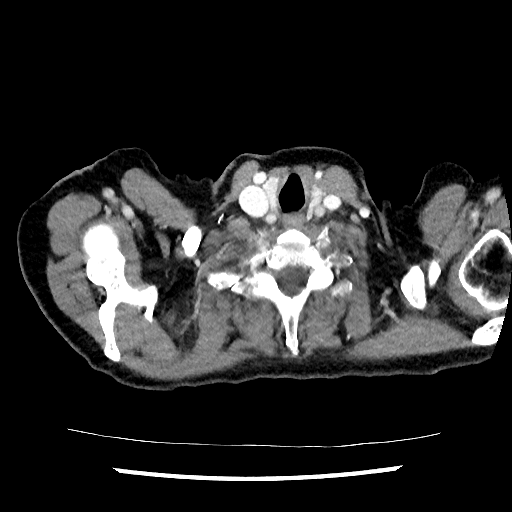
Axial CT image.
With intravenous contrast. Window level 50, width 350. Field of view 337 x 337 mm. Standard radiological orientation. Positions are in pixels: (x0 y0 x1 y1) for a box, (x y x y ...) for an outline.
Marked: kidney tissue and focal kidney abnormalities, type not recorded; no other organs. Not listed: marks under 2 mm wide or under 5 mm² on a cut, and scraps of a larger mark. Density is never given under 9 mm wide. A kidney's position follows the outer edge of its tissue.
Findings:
This slice is about 28 cm above the level of the kidneys and shows no kidney.